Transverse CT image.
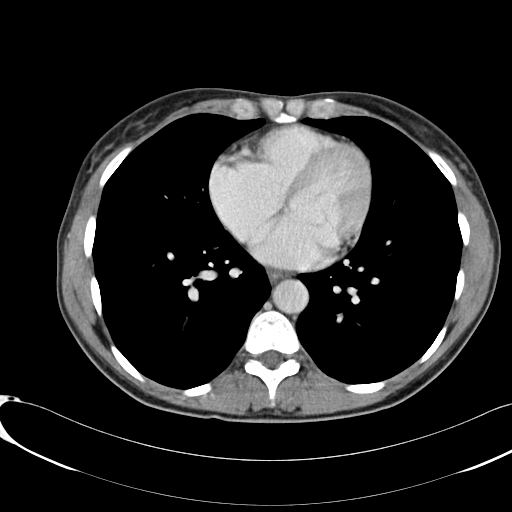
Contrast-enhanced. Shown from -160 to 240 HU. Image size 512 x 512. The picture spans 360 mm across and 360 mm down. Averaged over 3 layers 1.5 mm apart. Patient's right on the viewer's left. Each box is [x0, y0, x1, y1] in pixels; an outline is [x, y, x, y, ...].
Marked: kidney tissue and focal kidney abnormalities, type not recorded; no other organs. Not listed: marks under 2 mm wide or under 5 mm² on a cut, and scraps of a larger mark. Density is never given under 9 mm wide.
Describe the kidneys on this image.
No kidney is on this slice, which lies about 7 cm above the level of the kidneys.